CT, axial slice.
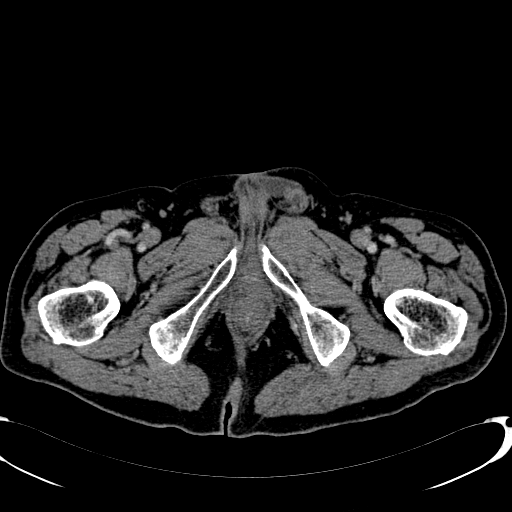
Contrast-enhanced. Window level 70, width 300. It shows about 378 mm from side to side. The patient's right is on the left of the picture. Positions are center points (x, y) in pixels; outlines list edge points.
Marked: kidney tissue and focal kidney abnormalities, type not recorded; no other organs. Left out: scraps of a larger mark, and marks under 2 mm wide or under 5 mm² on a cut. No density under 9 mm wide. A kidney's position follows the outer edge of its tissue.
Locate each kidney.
No kidney is on this slice, which lies about 19 cm below the level of the kidneys.
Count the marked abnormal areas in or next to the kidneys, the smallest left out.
None.